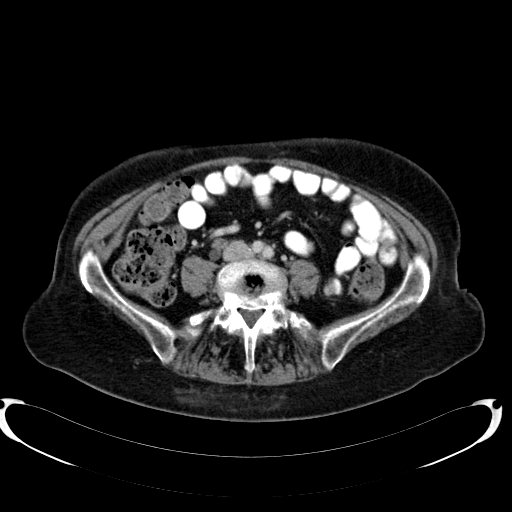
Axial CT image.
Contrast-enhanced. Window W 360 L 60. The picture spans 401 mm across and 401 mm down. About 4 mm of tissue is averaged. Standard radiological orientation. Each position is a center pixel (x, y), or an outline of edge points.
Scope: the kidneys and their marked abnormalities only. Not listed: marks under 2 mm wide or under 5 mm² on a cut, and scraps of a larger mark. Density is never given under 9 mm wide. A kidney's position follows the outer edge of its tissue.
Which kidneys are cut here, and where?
The slice lies below the level of the kidneys, by less than 3 cm; no kidney tissue is cut.
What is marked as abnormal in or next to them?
None.